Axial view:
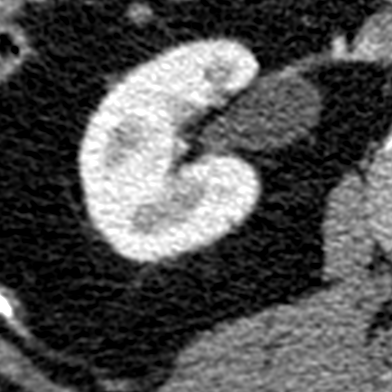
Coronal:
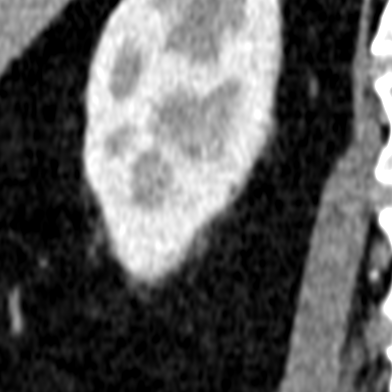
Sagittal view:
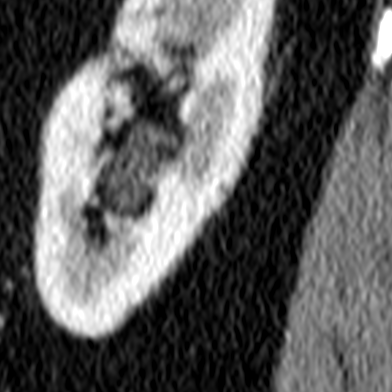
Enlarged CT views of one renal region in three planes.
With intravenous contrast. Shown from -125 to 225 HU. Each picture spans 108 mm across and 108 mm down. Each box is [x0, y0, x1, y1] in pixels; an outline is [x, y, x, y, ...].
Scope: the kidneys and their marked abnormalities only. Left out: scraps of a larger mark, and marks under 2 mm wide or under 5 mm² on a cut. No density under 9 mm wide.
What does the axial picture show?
Right kidney tissue: outline [200, 39, 233, 39, 236, 44, 242, 45, 245, 51, 256, 59, 256, 78, 249, 80, 247, 85, 242, 90, 236, 91, 233, 96, 228, 96, 223, 101, 216, 102, 215, 106, 200, 110, 193, 117, 180, 122, 180, 127, 174, 132, 174, 138, 180, 143, 180, 151, 175, 154, 172, 162, 172, 173, 178, 174, 184, 169, 189, 169, 191, 164, 208, 161, 211, 158, 233, 158, 236, 161, 244, 161, 256, 176, 258, 193, 256, 203, 253, 206, 253, 211, 241, 223, 228, 215, 226, 217, 228, 223, 226, 233, 222, 237, 211, 240, 209, 245, 192, 248, 190, 253, 181, 256, 165, 256, 160, 259, 135, 259, 129, 256, 121, 256, 117, 249, 110, 245, 102, 234, 99, 234, 93, 225, 93, 214, 88, 212, 88, 202, 79, 176, 79, 154, 85, 140, 85, 132, 88, 124, 93, 121, 96, 110, 104, 104, 104, 99, 121, 80, 129, 74, 135, 74, 140, 66, 145, 66, 151, 63, 154, 58, 159, 58, 164, 53, 170, 52, 173, 47, 182, 44, 197, 44].
Focal abnormality of the right kidney, at [224, 213, 239, 233]; under 5 mm on this cut.
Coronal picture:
Right kidney tissue: outline [126, 0, 278, 0, 278, 71, 274, 91, 273, 116, 266, 122, 269, 133, 263, 150, 248, 171, 243, 186, 229, 193, 232, 197, 231, 203, 202, 231, 201, 236, 172, 269, 155, 281, 142, 281, 134, 277, 121, 259, 109, 235, 103, 210, 89, 182, 83, 163, 90, 68, 106, 35, 109, 22] (cut off by the picture's edge).
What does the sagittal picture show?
Right kidney tissue: outline [128, 0, 276, 0, 271, 18, 263, 70, 262, 107, 254, 136, 247, 148, 235, 182, 220, 192, 224, 197, 223, 204, 206, 222, 191, 242, 190, 247, 182, 254, 158, 286, 108, 335, 95, 339, 74, 337, 63, 327, 57, 325, 48, 312, 37, 281, 34, 258, 34, 236, 42, 185, 44, 137, 60, 94, 74, 77, 92, 65, 106, 64, 109, 66, 106, 84, 106, 111, 101, 122, 99, 176, 94, 194, 83, 214, 86, 236, 95, 248, 103, 248, 113, 229, 126, 228, 140, 222, 150, 214, 158, 199, 162, 172, 181, 148, 186, 132, 183, 123, 183, 104, 192, 90, 193, 51, 190, 48, 166, 49, 164, 55, 171, 61, 167, 69, 161, 69, 143, 59, 131, 59, 126, 51, 117, 44, 117, 27, 121, 10] (cut off by the picture's edge).